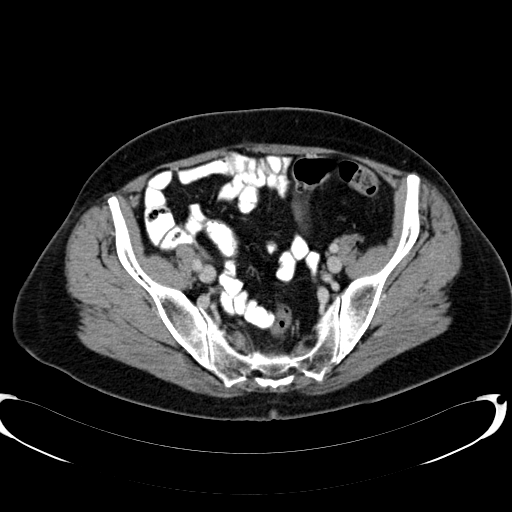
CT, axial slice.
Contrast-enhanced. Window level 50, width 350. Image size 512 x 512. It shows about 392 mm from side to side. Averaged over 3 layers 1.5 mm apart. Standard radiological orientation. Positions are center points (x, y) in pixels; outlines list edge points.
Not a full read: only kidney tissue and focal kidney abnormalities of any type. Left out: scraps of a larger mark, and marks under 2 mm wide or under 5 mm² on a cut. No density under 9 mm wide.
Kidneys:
The slice lies below the level of the kidneys, by roughly 9 cm; no kidney tissue is cut.